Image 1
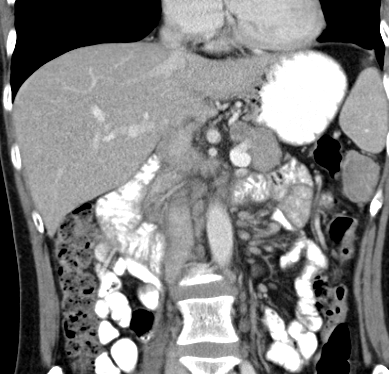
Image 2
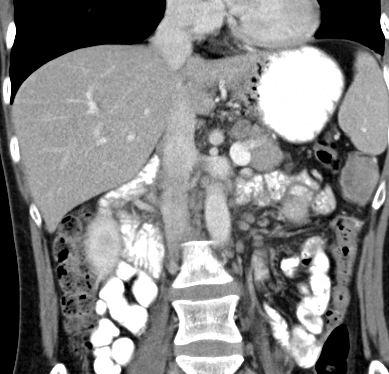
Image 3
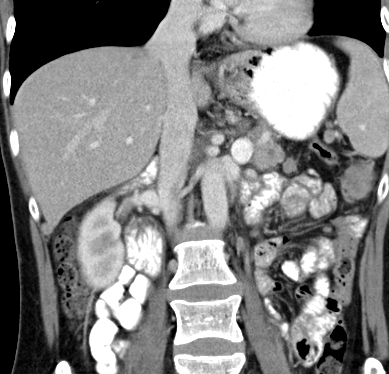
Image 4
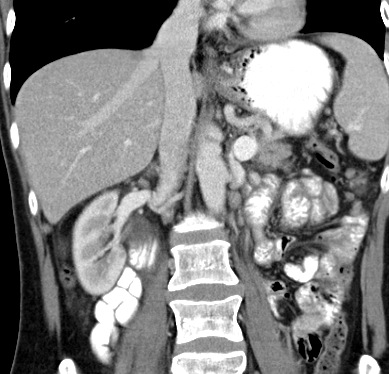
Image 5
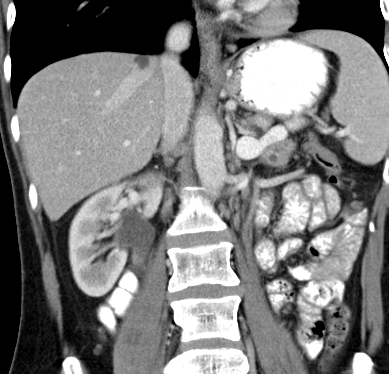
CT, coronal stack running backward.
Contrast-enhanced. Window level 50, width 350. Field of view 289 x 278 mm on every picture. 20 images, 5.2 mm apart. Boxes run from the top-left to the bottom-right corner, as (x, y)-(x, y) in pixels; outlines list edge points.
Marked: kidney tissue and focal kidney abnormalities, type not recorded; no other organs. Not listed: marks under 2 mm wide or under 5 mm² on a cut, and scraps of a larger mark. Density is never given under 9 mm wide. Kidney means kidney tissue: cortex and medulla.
The right kidney comes into view on image 2. On image 3, right kidney (77, 197)-(127, 291). No focal abnormality is marked on images 1 to 5.
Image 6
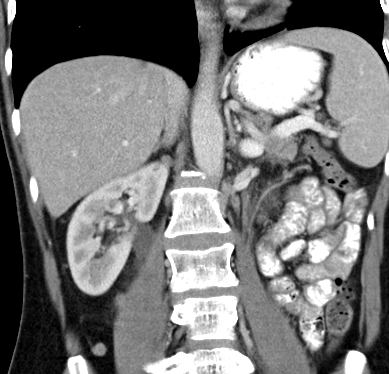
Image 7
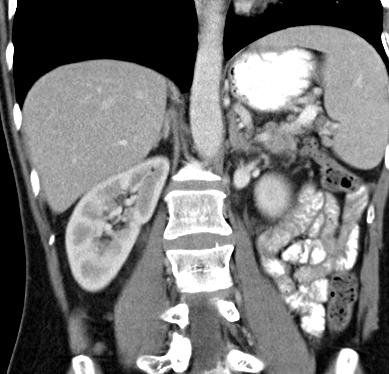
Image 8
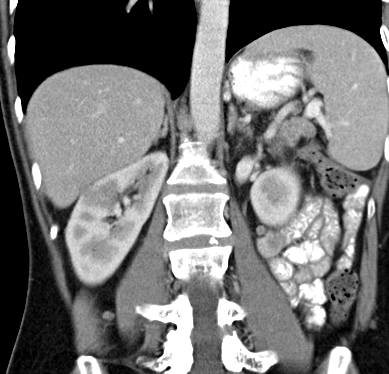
The left kidney comes into view on image 7. On image 8, right kidney outline (155, 152) (164, 153) (166, 155) (168, 159) (168, 169) (166, 171) (160, 192) (157, 196) (149, 217) (139, 231) (136, 240) (122, 263) (114, 273) (109, 278) (99, 284) (85, 283) (76, 274) (66, 241) (66, 229) (68, 226) (69, 219) (75, 208) (76, 203) (79, 200) (81, 193) (85, 192) (86, 197) (92, 202) (96, 202) (102, 196) (108, 196) (108, 191) (112, 183) (109, 181) (101, 183) (93, 189) (86, 191) (85, 189) (100, 178) (130, 165) (146, 155) and left kidney (249, 164)-(303, 229). The right kidney shows a focal abnormality that goes on past image 8.
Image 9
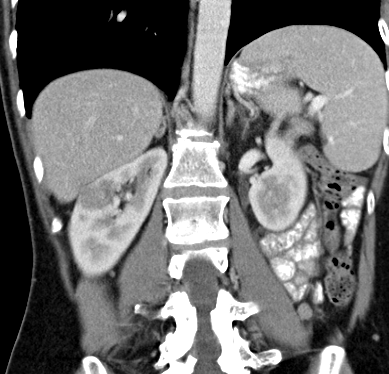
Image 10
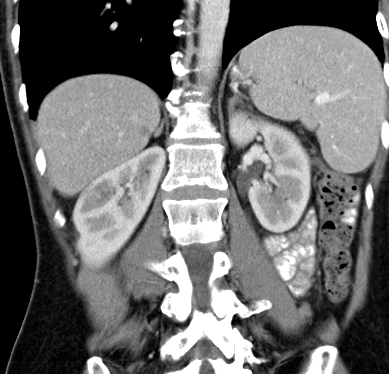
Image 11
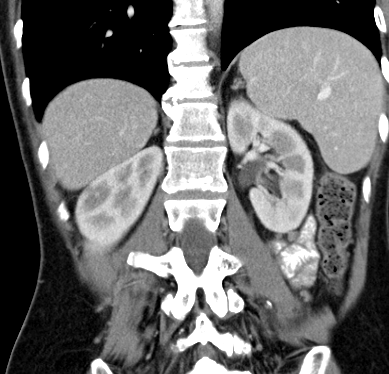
On image 10, right kidney outline (151, 146) (159, 146) (164, 151) (165, 163) (155, 193) (145, 214) (130, 236) (130, 238) (113, 257) (100, 266) (88, 265) (77, 249) (77, 239) (79, 235) (76, 230) (76, 226) (73, 219) (73, 212) (77, 200) (80, 195) (86, 191) (88, 194) (96, 194) (101, 199) (105, 199) (108, 196) (108, 192) (105, 187) (102, 185) (96, 189) (87, 189) (91, 181) (99, 175) (121, 164) and left kidney (227, 110)-(312, 234). Focal abnormality of the right kidney, lateral middle third, 28 x 18 mm, on images 8 to 10, widest on image 9 at (79, 179)-(114, 209); average density 75 HU, lower than the kidney tissue beside it (about 135 HU).
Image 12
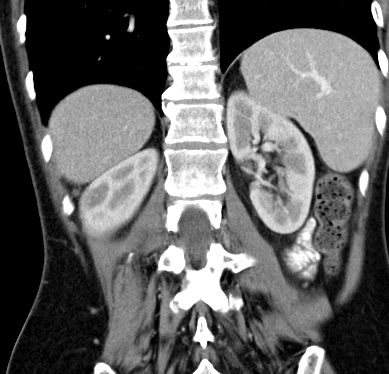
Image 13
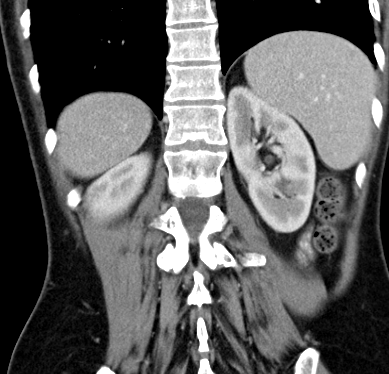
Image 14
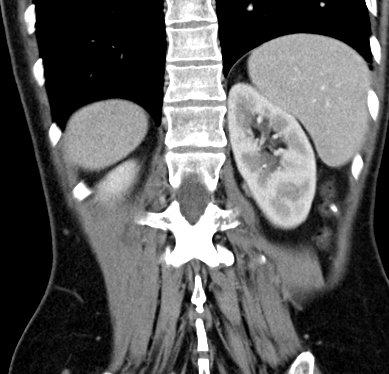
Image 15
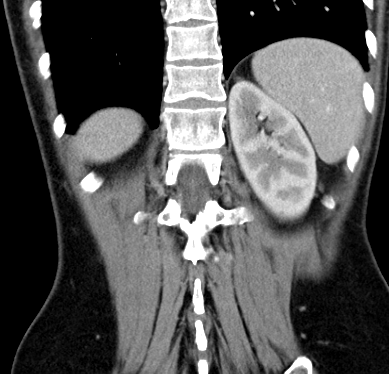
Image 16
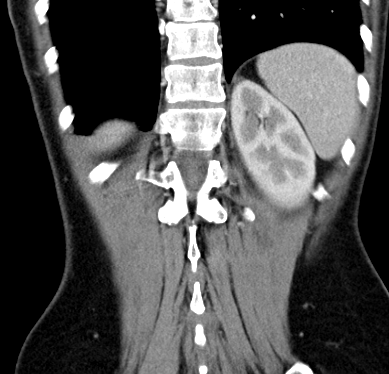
On image 16, left kidney (228, 77)-(318, 207). No focal abnormality is marked on images 12 to 16. Right kidney: last seen on image 14.
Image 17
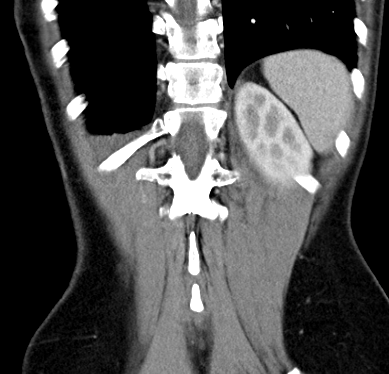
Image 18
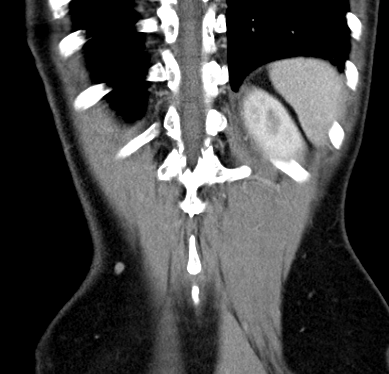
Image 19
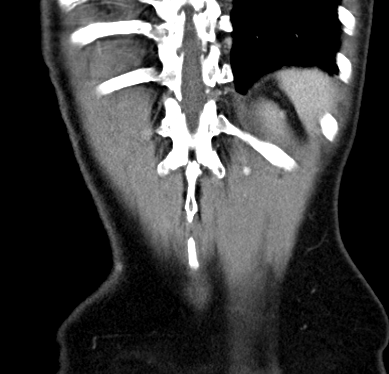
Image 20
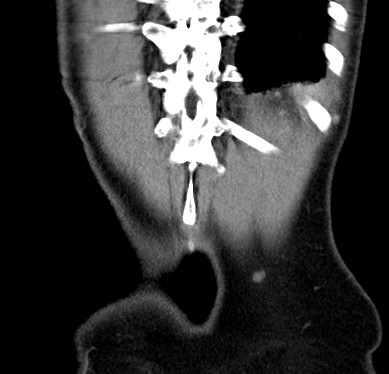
On image 17, left kidney (233, 79)-(315, 189). No focal abnormality is marked on images 17 to 20. The left kidney ends on image 19.
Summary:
The right kidney measures about 12.5 cm from pole to pole (tissue volume about 170 mL), with one marked focal abnormality seen on these images.
The left kidney measures about 12 cm from pole to pole (tissue volume about 180 mL), with no marked focal abnormalities.